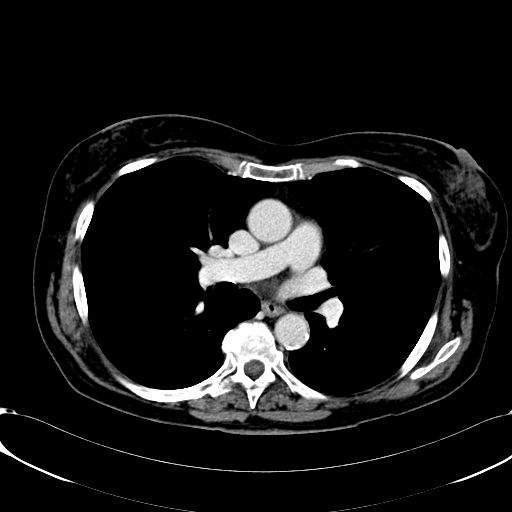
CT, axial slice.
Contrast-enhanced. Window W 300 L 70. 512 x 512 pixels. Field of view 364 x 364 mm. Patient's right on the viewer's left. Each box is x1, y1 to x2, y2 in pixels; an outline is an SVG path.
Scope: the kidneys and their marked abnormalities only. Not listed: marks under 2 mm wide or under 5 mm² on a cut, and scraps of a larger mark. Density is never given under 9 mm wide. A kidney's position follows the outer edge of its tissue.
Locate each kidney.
The slice lies above the level of the kidneys, by about 17 cm; no kidney tissue is cut.
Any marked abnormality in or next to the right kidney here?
No.
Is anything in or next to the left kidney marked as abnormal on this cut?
No.